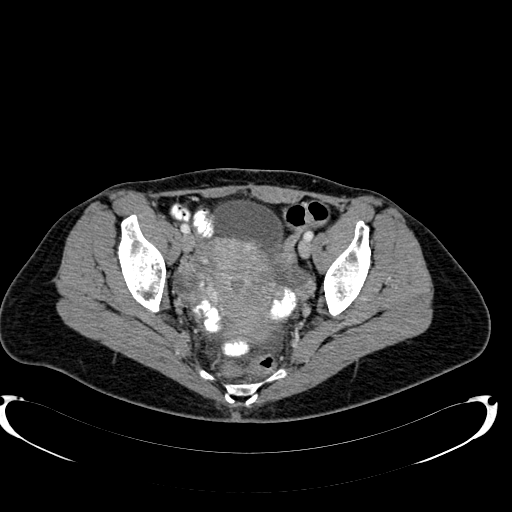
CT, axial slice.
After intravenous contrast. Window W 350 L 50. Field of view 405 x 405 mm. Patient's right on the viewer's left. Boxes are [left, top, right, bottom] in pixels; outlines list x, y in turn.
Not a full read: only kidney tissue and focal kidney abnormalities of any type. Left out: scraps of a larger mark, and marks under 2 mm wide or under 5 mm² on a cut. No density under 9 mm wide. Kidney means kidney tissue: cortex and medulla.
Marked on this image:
This slice is roughly 14 cm below the level of the kidney and shows no kidney.